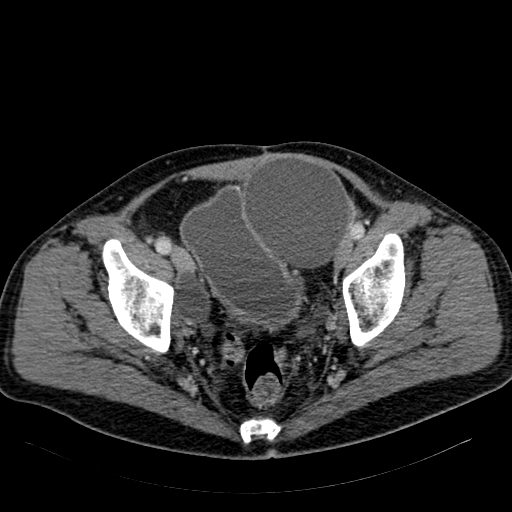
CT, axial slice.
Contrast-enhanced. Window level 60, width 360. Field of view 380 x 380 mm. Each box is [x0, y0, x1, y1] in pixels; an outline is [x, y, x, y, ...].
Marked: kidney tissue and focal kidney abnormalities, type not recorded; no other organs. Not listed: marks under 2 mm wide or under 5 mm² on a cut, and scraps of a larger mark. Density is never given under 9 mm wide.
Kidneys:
No kidney is on this slice, which lies roughly 13 cm below the level of the kidneys.